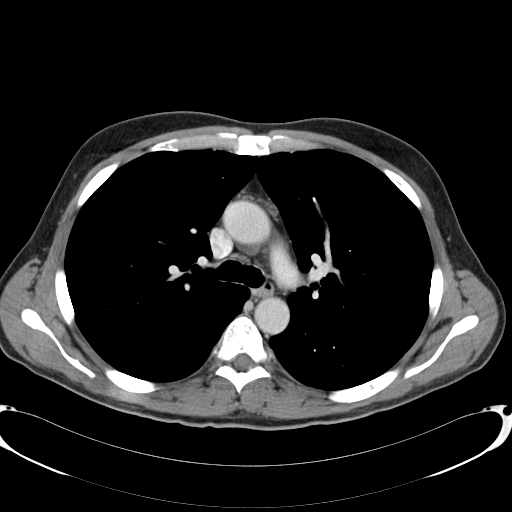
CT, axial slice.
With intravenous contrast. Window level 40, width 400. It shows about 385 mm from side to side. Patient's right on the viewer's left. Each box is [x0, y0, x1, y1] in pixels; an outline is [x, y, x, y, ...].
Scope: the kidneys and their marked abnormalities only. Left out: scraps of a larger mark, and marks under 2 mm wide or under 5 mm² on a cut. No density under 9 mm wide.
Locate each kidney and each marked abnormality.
No kidney is on this slice, which lies roughly 20 cm above the level of the kidneys.